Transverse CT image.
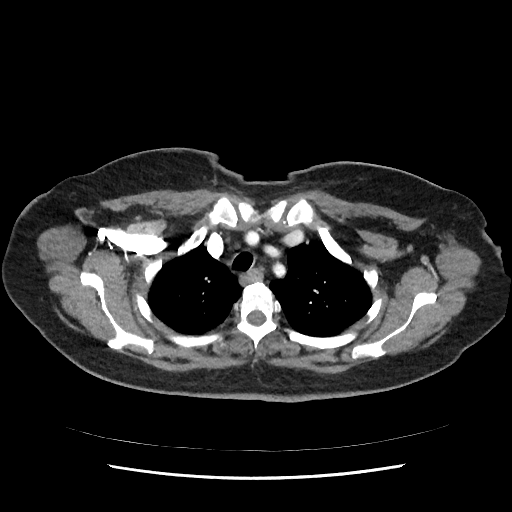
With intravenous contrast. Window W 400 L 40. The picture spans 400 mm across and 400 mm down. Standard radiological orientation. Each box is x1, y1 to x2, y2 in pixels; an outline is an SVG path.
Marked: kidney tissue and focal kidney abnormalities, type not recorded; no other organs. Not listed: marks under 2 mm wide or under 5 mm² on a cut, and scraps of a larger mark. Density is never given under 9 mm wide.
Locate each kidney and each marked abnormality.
The slice lies above the level of the kidneys, by roughly 18 cm; no kidney tissue is cut.